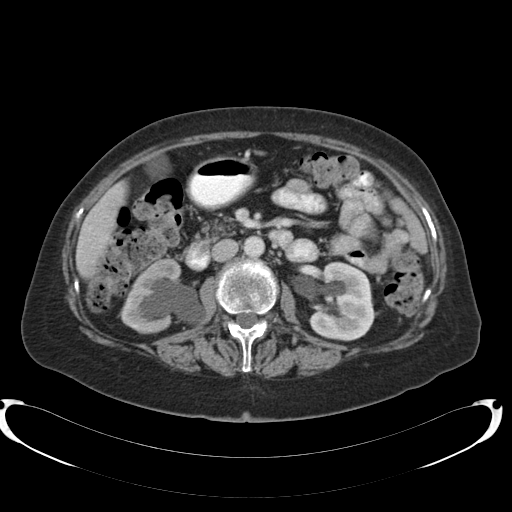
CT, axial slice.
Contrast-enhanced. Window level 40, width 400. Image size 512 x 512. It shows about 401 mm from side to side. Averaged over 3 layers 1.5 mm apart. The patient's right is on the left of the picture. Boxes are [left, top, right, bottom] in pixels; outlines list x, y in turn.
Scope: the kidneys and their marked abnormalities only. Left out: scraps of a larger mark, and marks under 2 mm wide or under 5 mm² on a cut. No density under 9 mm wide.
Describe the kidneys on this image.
The right renal parenchyma is at [119, 258, 182, 336]. Left kidney tissue: [308, 260, 377, 343]; the slice crosses its mid portion.
No focal abnormality is marked in either kidney on this image.